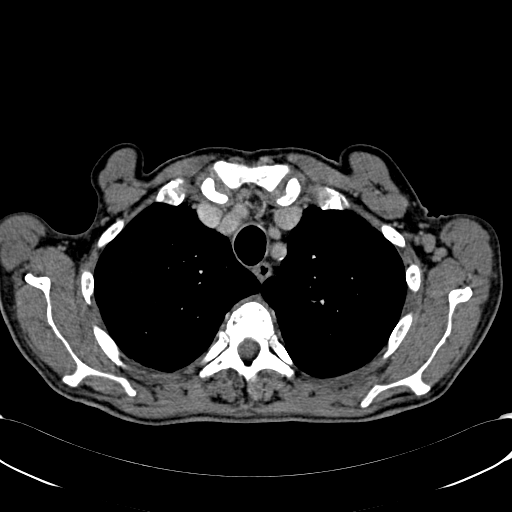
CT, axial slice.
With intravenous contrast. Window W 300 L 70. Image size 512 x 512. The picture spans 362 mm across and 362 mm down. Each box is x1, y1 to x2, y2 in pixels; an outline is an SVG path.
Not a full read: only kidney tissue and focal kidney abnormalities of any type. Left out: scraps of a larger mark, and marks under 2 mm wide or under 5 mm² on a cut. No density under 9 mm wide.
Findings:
This slice is about 24 cm above the level of the kidneys and shows no kidney.